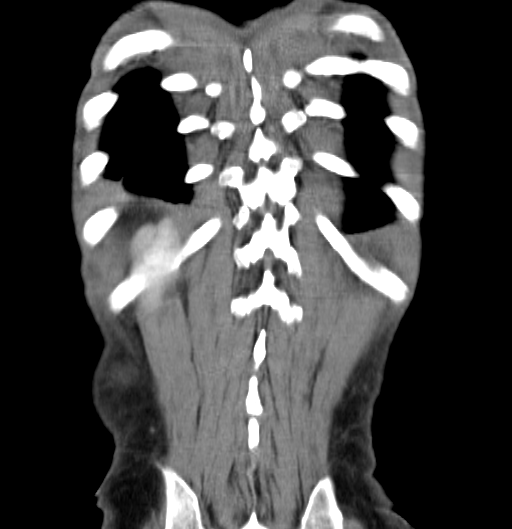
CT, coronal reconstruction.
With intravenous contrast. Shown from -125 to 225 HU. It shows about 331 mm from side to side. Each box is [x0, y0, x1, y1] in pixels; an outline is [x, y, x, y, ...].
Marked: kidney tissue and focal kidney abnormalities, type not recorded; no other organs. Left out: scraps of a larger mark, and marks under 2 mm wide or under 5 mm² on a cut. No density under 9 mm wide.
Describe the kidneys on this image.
Right kidney tissue: outline [159, 237, 170, 237, 174, 241, 175, 246, 173, 252, 173, 262, 170, 269, 165, 274, 163, 274, 158, 278, 149, 278, 141, 273, 140, 267, 147, 253, 147, 247, 150, 246]. The left kidney is not seen on this cut.
No abnormality is recorded in the right kidney on this cut.